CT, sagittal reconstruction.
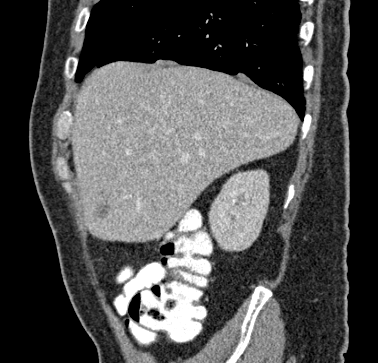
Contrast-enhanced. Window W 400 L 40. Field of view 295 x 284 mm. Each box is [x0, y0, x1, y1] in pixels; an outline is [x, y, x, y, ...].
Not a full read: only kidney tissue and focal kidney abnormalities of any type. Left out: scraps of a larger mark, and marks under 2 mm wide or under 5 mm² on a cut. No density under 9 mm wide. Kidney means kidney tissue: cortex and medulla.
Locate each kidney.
Right kidney tissue: [208, 168, 271, 251].
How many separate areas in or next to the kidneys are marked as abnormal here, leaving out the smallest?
None.
The right kidney shows no marked abnormality here.